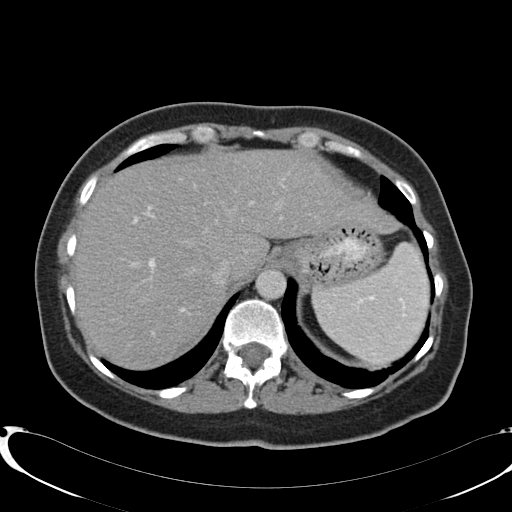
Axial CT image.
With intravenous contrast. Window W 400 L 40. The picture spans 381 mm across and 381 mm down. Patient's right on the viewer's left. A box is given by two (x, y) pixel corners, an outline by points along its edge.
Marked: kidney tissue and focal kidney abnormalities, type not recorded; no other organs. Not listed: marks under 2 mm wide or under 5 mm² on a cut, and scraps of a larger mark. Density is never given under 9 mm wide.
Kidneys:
The slice lies above the level of the kidneys, by less than 3 cm; no kidney tissue is cut.